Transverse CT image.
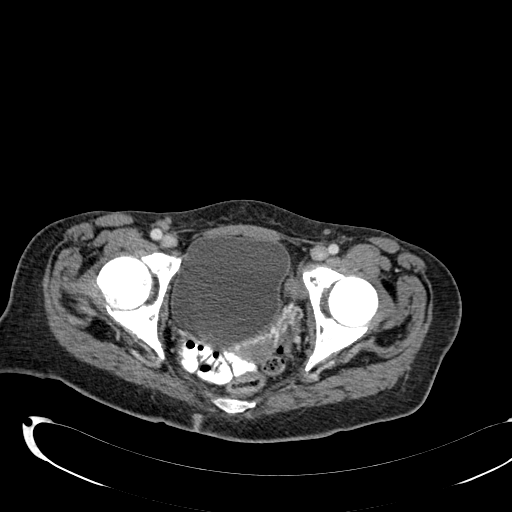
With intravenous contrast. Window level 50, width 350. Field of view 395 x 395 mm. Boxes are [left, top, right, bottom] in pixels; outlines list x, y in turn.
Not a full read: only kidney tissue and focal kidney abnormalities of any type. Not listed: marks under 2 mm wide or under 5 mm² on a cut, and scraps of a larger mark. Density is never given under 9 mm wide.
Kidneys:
No kidney is on this slice, which lies about 13 cm below the level of the kidneys.